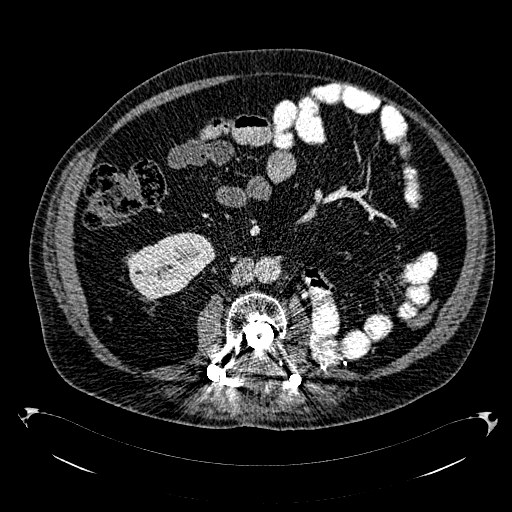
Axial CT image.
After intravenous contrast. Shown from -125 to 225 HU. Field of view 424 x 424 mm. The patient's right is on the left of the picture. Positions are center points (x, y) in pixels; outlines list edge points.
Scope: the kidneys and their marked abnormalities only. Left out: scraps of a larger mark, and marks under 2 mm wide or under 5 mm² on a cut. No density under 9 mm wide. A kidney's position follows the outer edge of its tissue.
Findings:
Right kidney tissue: outline (180, 233) (193, 233) (206, 239) (213, 248) (215, 254) (215, 257) (213, 255) (213, 256) (213, 261) (195, 275) (179, 291) (169, 296) (150, 298) (141, 293) (131, 282) (130, 261) (132, 262) (145, 249) (165, 238) (173, 235) (179, 235), cut through its lower pole. The left kidney is not seen on this cut.
0.6 x 0.3 cm abnormality of the right kidney, lateral part, at center (139, 272).